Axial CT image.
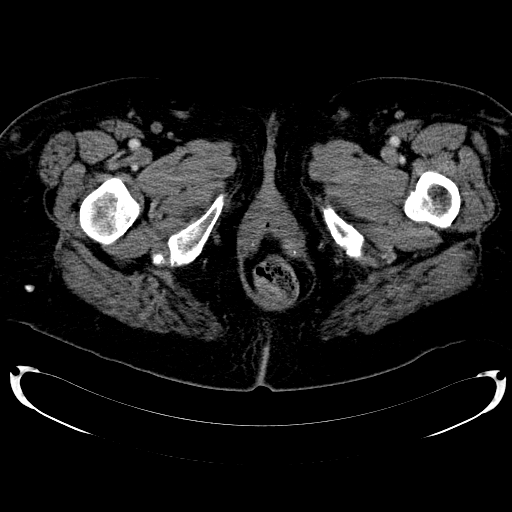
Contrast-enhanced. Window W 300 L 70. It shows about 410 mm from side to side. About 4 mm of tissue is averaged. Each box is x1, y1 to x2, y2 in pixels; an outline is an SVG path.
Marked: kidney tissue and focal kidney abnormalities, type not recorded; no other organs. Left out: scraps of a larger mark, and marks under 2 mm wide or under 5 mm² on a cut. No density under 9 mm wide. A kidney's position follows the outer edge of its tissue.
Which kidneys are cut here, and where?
The slice lies below the level of the kidney, by roughly 21 cm; no kidney tissue is cut.
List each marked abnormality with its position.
None.